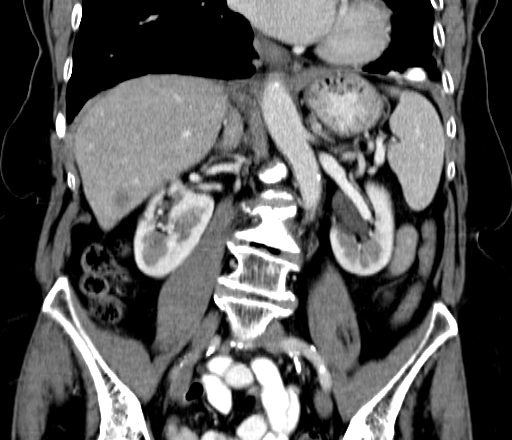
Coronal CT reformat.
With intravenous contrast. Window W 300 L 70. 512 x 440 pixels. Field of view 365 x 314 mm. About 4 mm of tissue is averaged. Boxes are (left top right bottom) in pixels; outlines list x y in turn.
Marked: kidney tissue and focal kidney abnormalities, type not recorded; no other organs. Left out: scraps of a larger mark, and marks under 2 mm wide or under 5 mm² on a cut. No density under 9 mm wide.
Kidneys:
The right renal parenchyma is at (132 179 216 280). The left renal parenchyma is at (328 182 395 278).
- Focal lesion of the right kidney, at (139 214 148 222); under 5 mm on this cut.
No focal lesion is recorded in the left kidney on this cut.